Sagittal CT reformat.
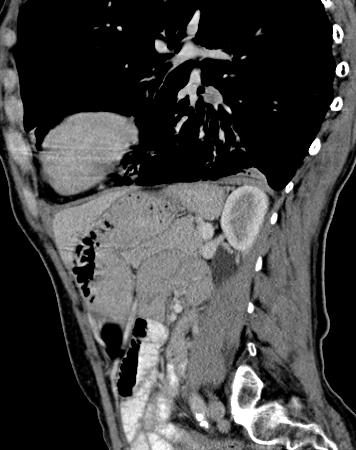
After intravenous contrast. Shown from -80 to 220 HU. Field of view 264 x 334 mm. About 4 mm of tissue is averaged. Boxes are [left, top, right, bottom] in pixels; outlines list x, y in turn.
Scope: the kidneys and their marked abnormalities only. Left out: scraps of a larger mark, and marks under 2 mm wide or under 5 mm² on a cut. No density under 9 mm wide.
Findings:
Left kidney tissue: [219, 184, 271, 257].
No focal abnormality is marked in the left kidney on this image.